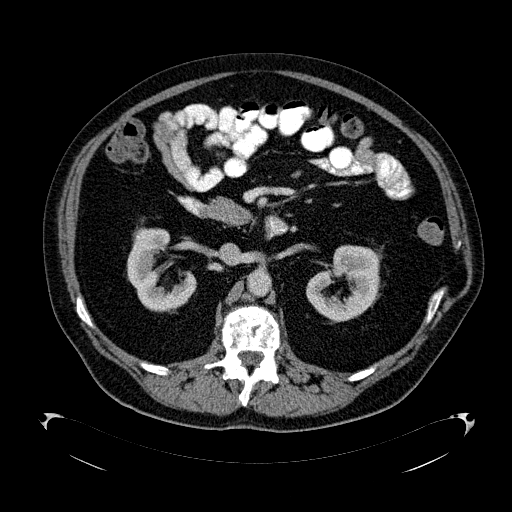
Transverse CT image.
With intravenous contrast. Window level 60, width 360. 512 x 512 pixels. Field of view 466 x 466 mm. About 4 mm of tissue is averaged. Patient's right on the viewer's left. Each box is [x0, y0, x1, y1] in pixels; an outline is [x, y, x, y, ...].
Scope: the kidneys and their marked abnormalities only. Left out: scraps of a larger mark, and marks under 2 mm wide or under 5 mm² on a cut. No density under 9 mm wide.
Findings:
Right kidney tissue: [125, 226, 199, 313]. The left renal parenchyma is at [304, 243, 381, 323].
| Finding and side | Description | Size on this cut | Attenuation | Position |
|---|---|---|---|---|
| lesion, right kidney | posterior part | 10 by 7 mm | - | [167, 307, 179, 315] |
The left kidney shows no marked lesion here.